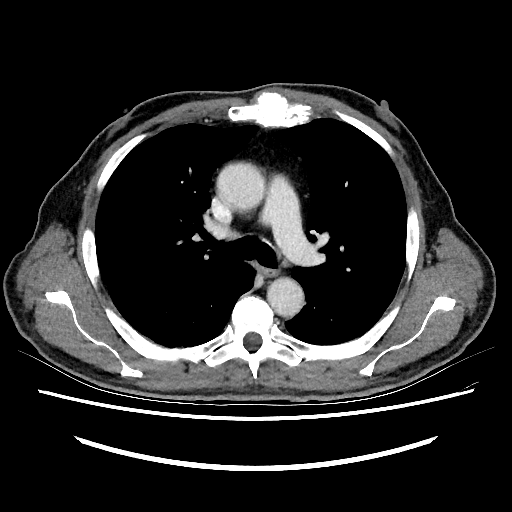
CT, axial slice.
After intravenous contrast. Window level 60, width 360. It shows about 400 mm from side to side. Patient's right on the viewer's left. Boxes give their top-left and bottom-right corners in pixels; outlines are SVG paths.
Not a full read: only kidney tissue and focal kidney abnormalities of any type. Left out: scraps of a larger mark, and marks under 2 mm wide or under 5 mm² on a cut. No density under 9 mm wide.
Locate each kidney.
No kidney is on this slice, which lies roughly 14 cm above the level of the kidneys.
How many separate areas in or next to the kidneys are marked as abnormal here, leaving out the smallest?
None.